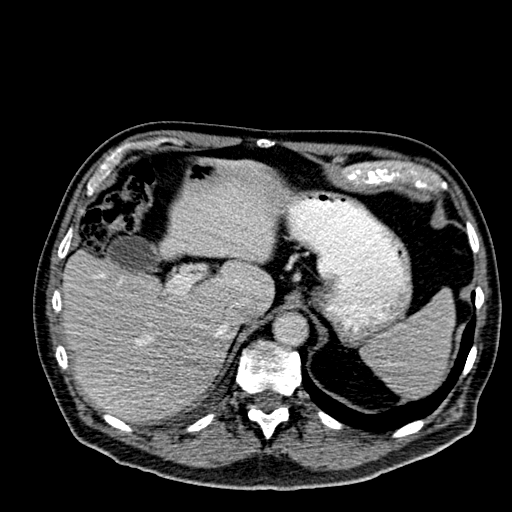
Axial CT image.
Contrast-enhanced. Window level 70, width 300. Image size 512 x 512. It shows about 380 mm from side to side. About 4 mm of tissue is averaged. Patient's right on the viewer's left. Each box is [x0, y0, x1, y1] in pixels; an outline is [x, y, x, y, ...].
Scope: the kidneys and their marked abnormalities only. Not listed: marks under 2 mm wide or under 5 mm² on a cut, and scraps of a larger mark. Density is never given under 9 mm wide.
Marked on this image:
This slice is less than 3 cm above the level of the kidney and shows no kidney.